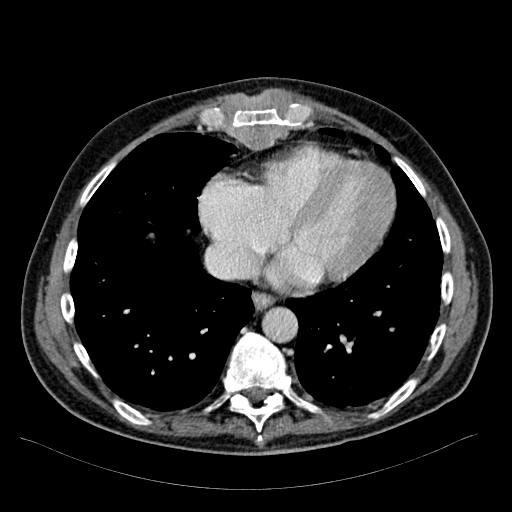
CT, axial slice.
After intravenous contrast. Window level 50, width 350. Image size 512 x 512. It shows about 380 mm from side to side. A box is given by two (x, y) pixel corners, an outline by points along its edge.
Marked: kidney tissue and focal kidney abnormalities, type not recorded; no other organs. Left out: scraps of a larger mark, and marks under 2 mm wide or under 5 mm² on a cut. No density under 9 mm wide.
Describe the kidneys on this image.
No kidney is on this slice, which lies about 8 cm above the level of the kidneys.